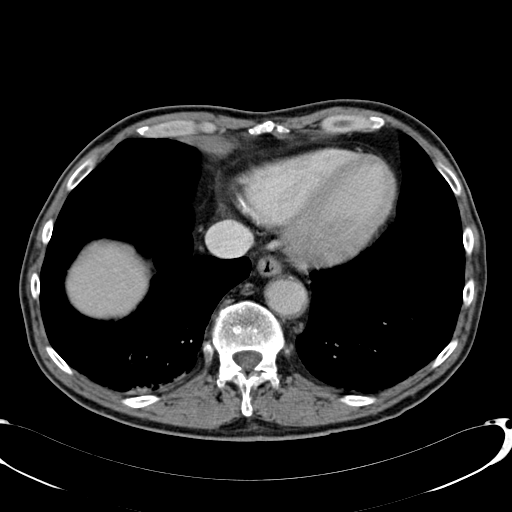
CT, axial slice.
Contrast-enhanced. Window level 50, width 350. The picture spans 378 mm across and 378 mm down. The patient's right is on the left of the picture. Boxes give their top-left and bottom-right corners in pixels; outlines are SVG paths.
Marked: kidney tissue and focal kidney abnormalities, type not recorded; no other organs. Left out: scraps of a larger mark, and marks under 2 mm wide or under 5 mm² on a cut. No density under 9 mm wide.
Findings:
This slice is about 6 cm above the level of the kidneys and shows no kidney.